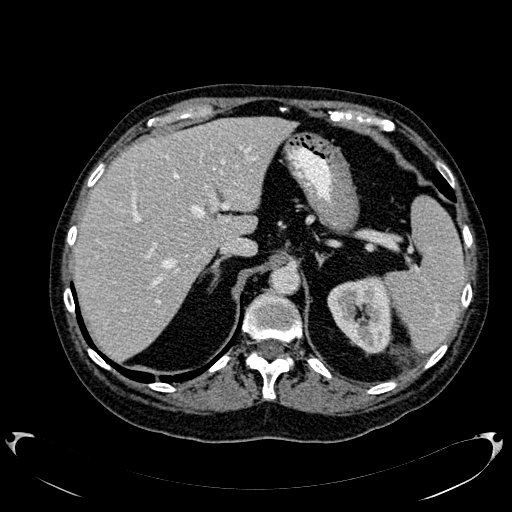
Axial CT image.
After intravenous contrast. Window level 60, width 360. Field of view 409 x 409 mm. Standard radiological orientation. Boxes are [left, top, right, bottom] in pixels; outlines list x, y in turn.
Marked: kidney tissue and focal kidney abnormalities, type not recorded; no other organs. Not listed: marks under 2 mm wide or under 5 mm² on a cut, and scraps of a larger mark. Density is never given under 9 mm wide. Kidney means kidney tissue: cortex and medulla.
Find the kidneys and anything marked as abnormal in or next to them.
The right kidney ends at about this level. Left kidney tissue: outline [366, 278, 378, 278, 380, 280, 387, 293, 389, 307, 391, 308, 391, 325, 389, 326, 389, 329, 391, 330, 391, 338, 389, 339, 389, 342, 383, 351, 378, 353, 367, 353, 363, 351, 360, 347, 358, 347, 356, 344, 354, 344, 335, 323, 333, 315, 330, 312, 328, 305, 329, 293, 335, 287, 346, 282, 356, 282, 357, 280].
[{"finding": "abnormality", "kidney": "left", "notes": "seen only at its margin on this cut", "location": "[390, 343, 413, 359]"}]